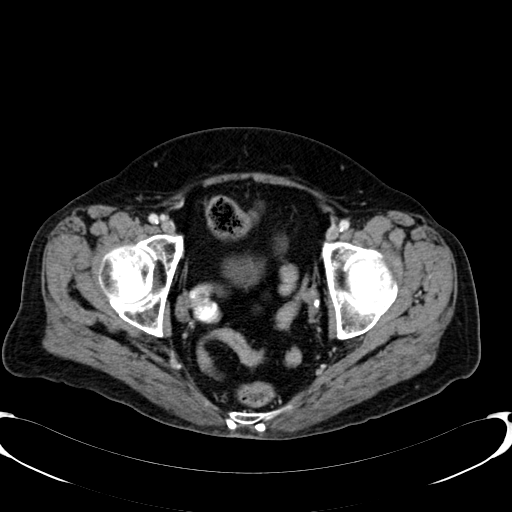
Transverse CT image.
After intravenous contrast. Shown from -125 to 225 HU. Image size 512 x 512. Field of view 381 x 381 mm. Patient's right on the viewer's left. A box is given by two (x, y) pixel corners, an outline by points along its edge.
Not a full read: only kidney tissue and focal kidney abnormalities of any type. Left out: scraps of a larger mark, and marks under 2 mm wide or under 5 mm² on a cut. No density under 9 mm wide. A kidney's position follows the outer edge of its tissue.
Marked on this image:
No kidney is on this slice, which lies roughly 12 cm below the level of the kidney.